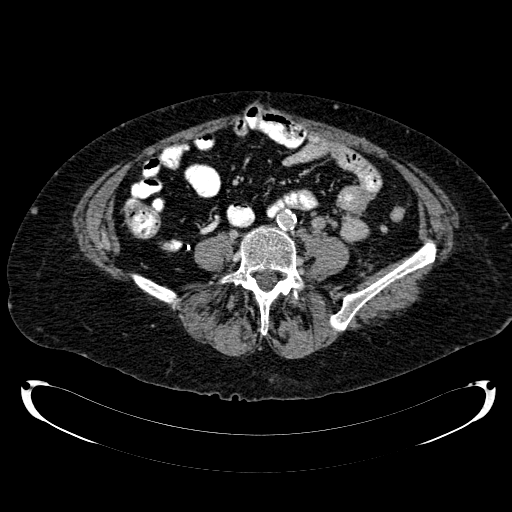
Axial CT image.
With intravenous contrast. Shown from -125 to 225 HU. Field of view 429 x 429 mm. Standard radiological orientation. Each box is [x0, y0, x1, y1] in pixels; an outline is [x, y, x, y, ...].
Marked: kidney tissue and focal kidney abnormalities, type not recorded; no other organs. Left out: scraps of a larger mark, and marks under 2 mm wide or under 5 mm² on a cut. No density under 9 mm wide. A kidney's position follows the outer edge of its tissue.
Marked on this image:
No kidney is on this slice, which lies about 3 cm below the level of the kidney.